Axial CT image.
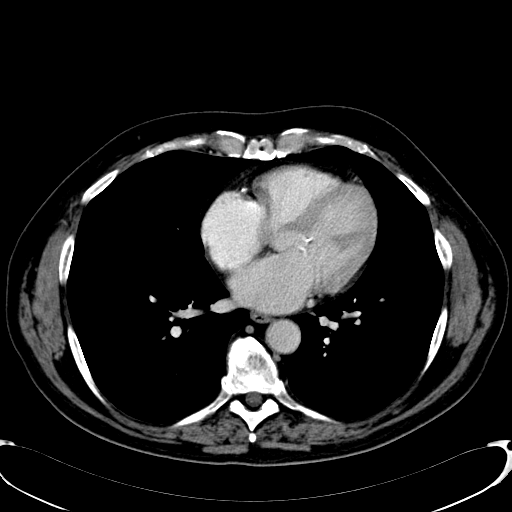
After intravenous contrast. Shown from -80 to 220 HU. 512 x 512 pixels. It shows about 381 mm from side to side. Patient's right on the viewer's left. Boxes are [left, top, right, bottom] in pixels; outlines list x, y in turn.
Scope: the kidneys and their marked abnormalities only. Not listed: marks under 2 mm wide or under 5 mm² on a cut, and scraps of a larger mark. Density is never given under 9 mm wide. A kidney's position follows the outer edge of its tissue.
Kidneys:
No kidney is on this slice, which lies about 12 cm above the level of the kidneys.